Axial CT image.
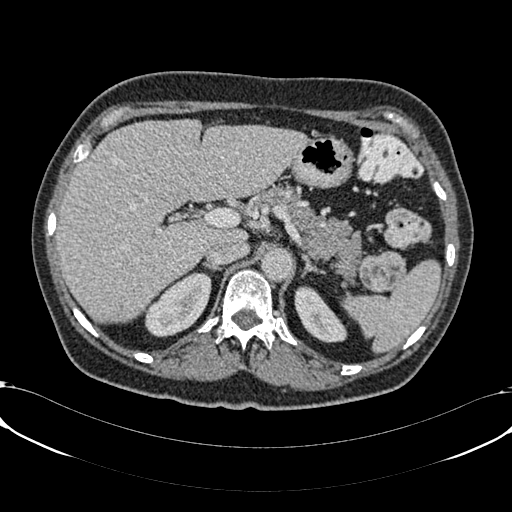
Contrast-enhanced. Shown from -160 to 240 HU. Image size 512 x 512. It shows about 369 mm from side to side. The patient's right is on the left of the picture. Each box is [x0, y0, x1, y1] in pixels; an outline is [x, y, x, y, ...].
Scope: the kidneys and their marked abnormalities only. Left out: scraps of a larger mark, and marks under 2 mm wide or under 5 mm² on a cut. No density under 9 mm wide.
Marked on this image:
Right kidney tissue: [143, 271, 213, 339], at the level of its upper third. The left renal parenchyma is at [293, 285, 349, 344], cut through its upper third.
No focal lesion is recorded in either kidney on this cut.